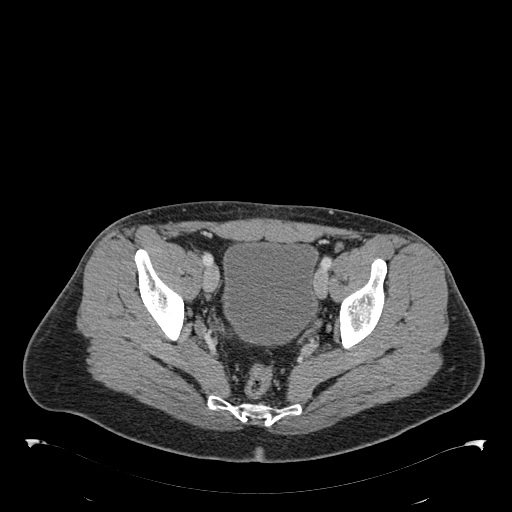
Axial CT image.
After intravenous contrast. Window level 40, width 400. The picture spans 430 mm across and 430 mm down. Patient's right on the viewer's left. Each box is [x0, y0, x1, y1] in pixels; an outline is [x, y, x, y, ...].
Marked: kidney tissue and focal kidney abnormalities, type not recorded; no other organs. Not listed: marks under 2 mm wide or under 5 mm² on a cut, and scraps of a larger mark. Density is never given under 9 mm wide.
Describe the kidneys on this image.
No kidney is on this slice, which lies roughly 16 cm below the level of the kidneys.